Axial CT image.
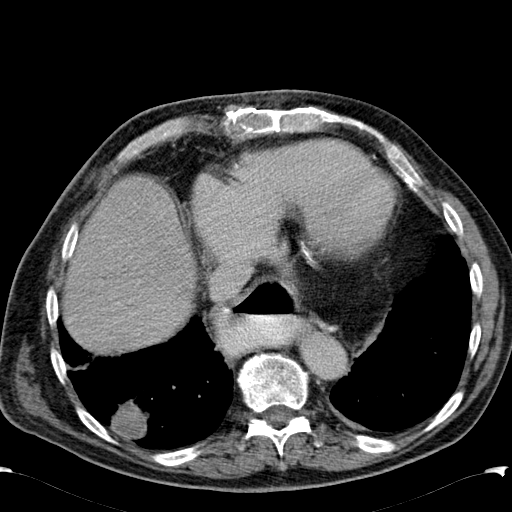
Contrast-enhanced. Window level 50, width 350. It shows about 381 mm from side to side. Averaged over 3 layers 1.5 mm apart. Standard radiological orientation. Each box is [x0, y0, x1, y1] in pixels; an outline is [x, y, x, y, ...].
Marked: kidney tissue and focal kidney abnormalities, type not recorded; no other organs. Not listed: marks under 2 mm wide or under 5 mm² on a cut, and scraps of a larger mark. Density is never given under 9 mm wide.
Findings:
The slice lies above the level of the kidneys, by about 5 cm; no kidney tissue is cut.